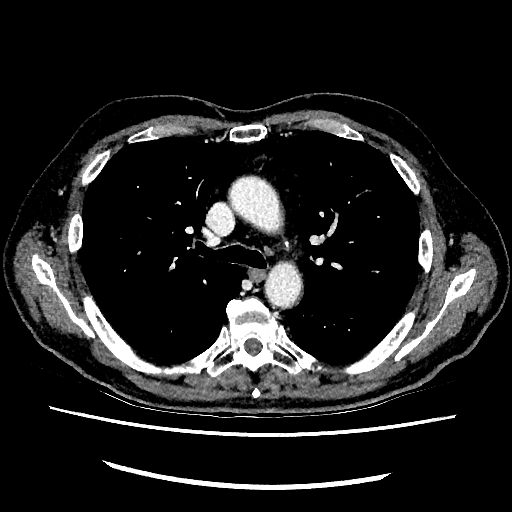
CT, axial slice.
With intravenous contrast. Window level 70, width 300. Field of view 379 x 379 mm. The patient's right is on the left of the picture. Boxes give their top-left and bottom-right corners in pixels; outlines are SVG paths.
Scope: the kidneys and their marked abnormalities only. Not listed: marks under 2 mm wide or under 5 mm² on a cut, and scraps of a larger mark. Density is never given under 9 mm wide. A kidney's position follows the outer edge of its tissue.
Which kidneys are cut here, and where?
This slice is about 18 cm above the level of the kidneys and shows no kidney.
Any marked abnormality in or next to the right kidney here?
No.
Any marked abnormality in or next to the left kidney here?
No.